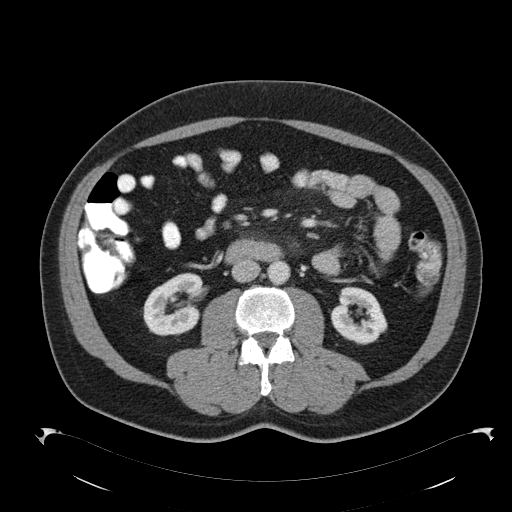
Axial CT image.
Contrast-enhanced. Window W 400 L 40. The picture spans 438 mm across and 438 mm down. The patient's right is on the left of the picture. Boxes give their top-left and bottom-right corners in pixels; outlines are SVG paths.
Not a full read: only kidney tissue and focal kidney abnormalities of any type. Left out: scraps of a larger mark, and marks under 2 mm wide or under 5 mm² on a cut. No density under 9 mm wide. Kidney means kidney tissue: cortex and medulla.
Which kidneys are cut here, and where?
Right kidney tissue: outline M184 273L195 274L198 278L201 279L202 287L200 289H197L193 293H188L183 290L175 291L166 301L165 311L167 313H181L184 309L193 308L198 311V322L190 329L183 330L179 333L159 334L150 329L147 323H145L144 307L146 304V300L157 288H159L165 282L173 279L174 277H178L180 274Z. Left kidney tissue: outline M344 288H359L365 290L372 294L379 303L383 316L388 324V328L382 332L378 338L372 343L353 342L343 336L341 333H339L333 326L331 322V316L337 306H345L347 308L346 311L351 323L357 325L367 322L370 324L373 320L368 311L363 305L357 302L345 305L341 302V291Z.
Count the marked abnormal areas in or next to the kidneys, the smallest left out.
One.
- 6 x 5 mm focal lesion of the left kidney, posterolateral part, at x1=366 y1=326 x2=374 y2=334.
The right kidney shows no marked focal lesion here.